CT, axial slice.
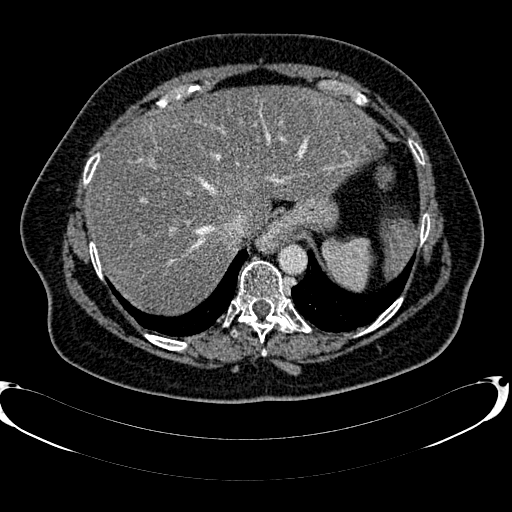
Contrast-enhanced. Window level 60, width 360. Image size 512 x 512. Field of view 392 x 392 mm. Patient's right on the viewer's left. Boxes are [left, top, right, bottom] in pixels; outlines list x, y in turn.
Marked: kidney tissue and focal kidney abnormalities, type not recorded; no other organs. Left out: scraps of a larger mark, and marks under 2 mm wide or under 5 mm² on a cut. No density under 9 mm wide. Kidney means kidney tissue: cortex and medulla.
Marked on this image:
The slice lies above the level of the kidneys, by about 4 cm; no kidney tissue is cut.